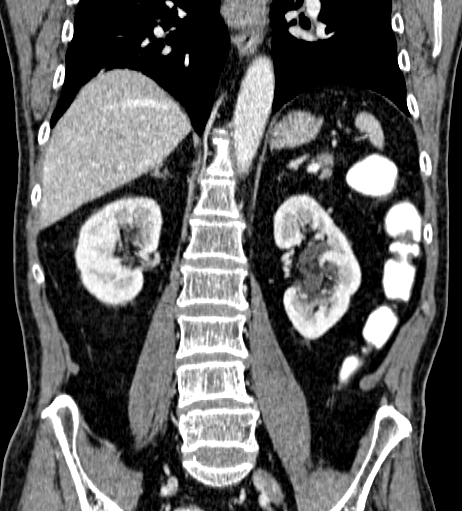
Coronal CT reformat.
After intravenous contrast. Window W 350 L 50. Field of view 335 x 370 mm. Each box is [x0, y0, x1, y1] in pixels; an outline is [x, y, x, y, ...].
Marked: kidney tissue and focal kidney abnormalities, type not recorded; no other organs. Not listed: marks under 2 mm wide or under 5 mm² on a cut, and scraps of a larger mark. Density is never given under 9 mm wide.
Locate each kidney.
Right kidney tissue: [73, 197, 165, 308]. Left kidney tissue: [271, 193, 363, 343].
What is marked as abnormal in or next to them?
No focal lesion is recorded in either kidney on this cut.